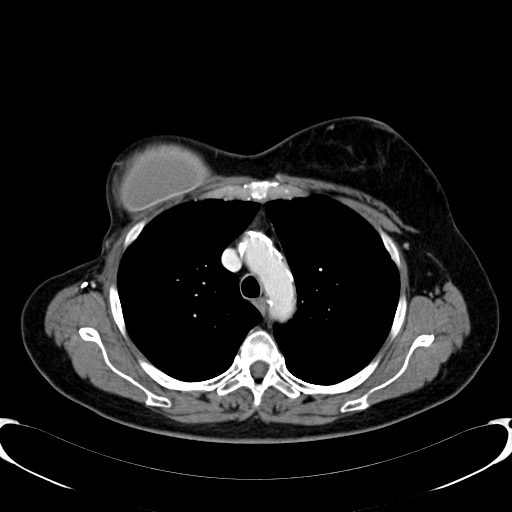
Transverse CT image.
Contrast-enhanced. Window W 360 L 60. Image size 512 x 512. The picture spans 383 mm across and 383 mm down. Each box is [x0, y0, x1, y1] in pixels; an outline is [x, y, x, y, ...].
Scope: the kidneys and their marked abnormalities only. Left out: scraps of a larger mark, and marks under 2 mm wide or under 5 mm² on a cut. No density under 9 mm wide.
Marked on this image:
This slice is roughly 20 cm above the level of the kidneys and shows no kidney.